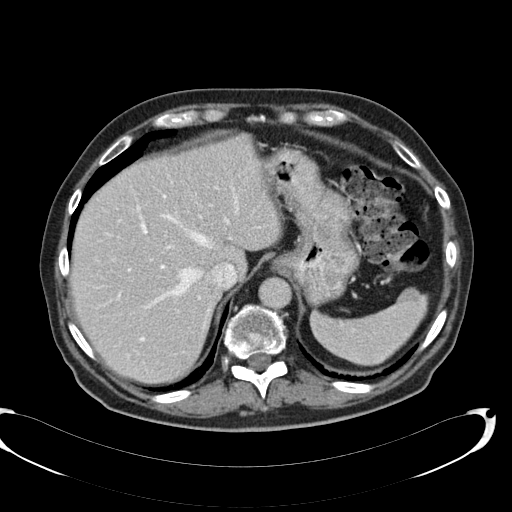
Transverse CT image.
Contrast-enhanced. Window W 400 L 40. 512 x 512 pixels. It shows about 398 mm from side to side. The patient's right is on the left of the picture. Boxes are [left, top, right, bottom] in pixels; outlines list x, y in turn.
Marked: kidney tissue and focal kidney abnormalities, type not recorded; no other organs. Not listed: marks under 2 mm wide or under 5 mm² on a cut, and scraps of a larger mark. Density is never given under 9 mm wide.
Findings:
This slice is roughly 4 cm above the level of the kidneys and shows no kidney.